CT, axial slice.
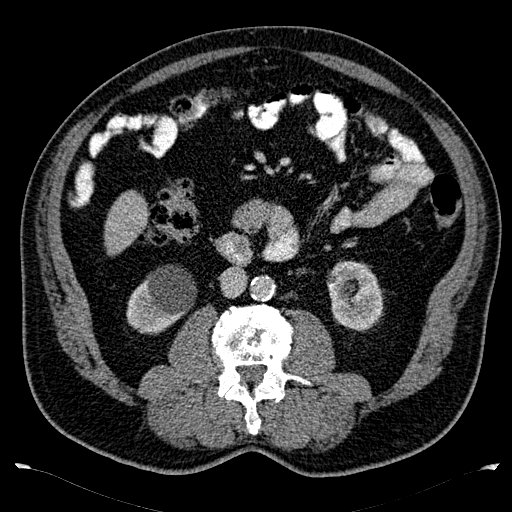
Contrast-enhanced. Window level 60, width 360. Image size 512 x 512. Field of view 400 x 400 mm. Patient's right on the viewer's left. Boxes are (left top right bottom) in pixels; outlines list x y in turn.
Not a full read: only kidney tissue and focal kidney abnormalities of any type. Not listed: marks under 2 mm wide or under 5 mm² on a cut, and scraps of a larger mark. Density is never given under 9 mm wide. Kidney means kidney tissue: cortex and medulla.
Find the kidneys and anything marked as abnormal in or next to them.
Right kidney tissue: outline (151 273 152 275 150 277 148 285 151 297 157 309 164 313 174 313 187 310 171 323 168 327 158 333 147 333 133 327 128 319 127 314 127 303 129 298 138 289 140 283), cut through its lower pole. Left kidney tissue: outline (342 261 355 261 359 264 366 266 375 276 385 298 385 308 382 319 374 326 361 332 341 325 334 316 332 300 327 282 332 284 335 281 336 277 333 274 331 274 331 271 338 263).
The right kidney has a focal abnormality of 4.1 x 3.8 cm, anteromedial part, outline (168 264 180 266 187 271 196 285 196 301 195 304 188 310 175 313 160 312 157 310 151 298 148 284 150 276 154 271); about 10 HU inside, near water density.
The left kidney has a focal abnormality of 0.8 x 0.6 cm, anteromedial part, at (327 273 337 285).